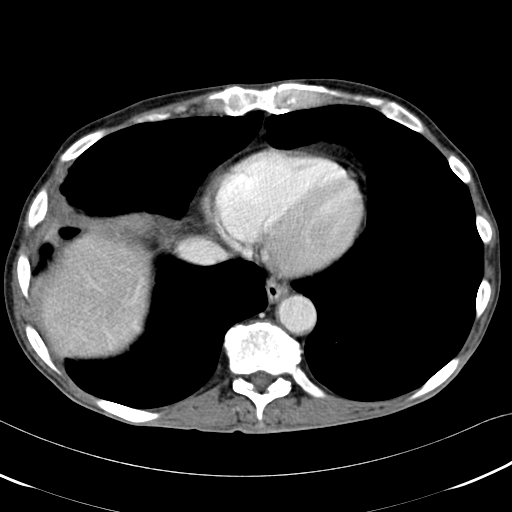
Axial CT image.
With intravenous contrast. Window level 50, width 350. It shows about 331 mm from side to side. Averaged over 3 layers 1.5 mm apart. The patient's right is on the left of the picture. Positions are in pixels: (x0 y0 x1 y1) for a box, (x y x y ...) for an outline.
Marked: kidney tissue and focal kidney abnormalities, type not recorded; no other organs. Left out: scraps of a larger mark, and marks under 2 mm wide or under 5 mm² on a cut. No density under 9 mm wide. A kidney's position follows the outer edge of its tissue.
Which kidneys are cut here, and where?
The slice lies above the level of the kidneys, by about 4 cm; no kidney tissue is cut.
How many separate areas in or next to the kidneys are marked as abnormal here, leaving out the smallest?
None.